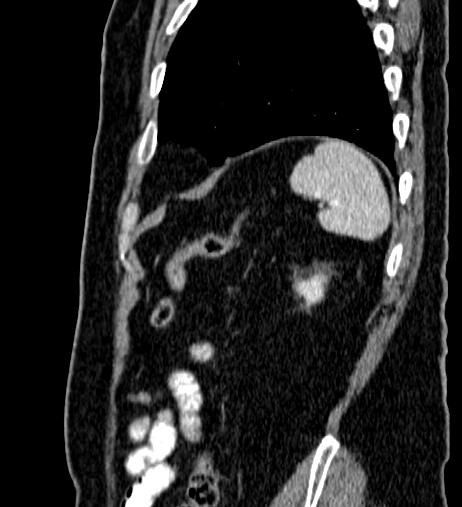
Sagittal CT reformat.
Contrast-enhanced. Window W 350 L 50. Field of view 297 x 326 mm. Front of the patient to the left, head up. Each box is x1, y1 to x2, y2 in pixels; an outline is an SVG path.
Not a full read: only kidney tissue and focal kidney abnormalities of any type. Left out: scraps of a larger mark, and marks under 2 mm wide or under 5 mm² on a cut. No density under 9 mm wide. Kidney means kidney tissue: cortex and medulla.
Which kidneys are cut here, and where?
Left kidney x1=290 y1=276 x2=326 y2=308.
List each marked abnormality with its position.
No focal abnormality is marked in the left kidney on this image.